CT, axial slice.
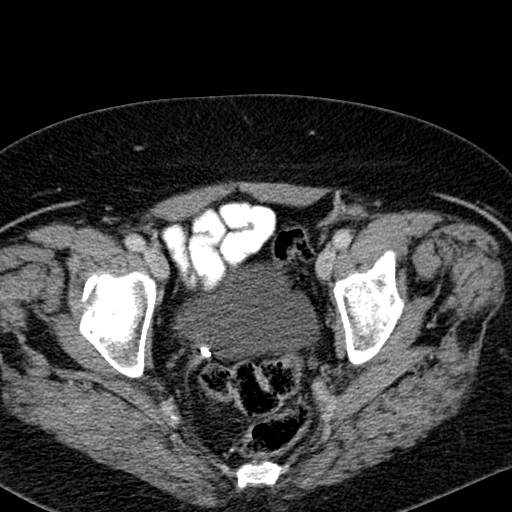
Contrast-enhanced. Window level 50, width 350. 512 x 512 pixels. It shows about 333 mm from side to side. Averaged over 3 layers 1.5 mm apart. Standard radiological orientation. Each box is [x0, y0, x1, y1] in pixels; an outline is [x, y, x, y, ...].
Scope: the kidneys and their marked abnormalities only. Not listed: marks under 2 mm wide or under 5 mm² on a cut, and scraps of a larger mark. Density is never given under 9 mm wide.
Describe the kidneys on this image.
The slice lies below the level of the kidneys, by about 13 cm; no kidney tissue is cut.